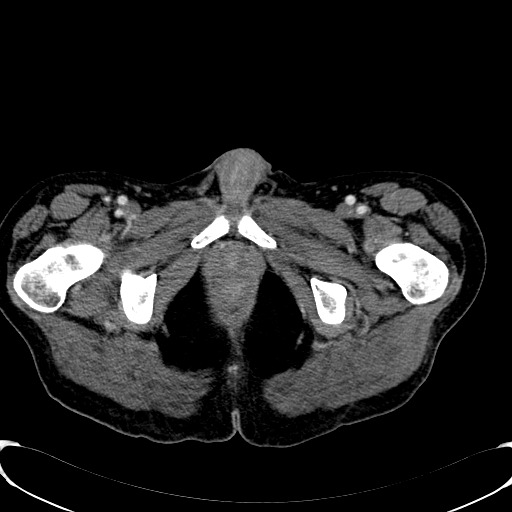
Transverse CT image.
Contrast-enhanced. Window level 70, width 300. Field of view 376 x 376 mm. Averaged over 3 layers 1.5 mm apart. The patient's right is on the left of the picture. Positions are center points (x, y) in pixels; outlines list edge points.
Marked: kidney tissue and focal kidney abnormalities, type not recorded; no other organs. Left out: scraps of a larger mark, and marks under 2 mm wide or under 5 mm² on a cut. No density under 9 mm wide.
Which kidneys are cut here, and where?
No kidney is on this slice, which lies about 19 cm below the level of the kidneys.
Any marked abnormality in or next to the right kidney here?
No.
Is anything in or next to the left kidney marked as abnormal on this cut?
No.